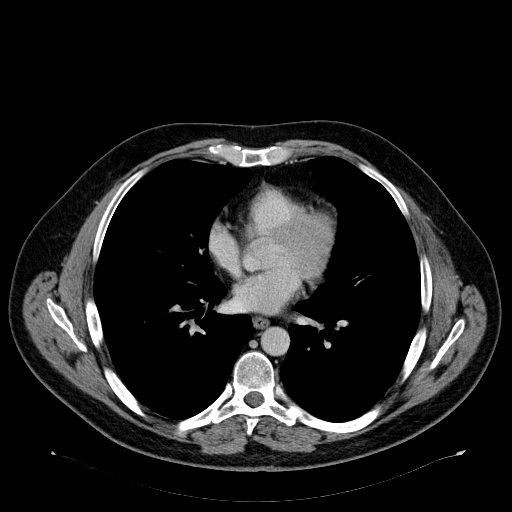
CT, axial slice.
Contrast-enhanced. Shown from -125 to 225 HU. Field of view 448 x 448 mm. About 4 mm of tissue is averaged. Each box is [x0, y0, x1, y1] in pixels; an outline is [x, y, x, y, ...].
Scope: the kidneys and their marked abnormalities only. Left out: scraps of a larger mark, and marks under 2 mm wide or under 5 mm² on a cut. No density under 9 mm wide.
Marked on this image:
The slice lies above the level of the kidneys, by roughly 12 cm; no kidney tissue is cut.